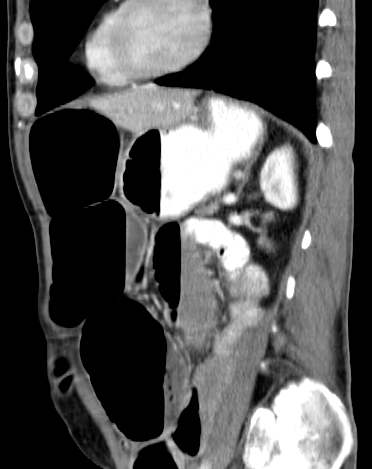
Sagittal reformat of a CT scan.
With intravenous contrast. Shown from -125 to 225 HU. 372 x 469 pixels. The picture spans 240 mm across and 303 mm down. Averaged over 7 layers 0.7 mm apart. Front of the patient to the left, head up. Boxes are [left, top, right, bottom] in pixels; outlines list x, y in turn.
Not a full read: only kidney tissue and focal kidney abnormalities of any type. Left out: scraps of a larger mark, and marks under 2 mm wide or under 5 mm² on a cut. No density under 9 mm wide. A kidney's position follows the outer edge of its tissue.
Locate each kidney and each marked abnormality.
Left kidney tissue: outline [280, 147, 289, 148, 292, 151, 293, 176, 297, 186, 297, 203, 290, 210, 278, 209, 268, 202, 264, 190, 261, 187, 261, 176, 266, 165, 267, 159, 275, 150].
The left kidney shows no marked lesion here.